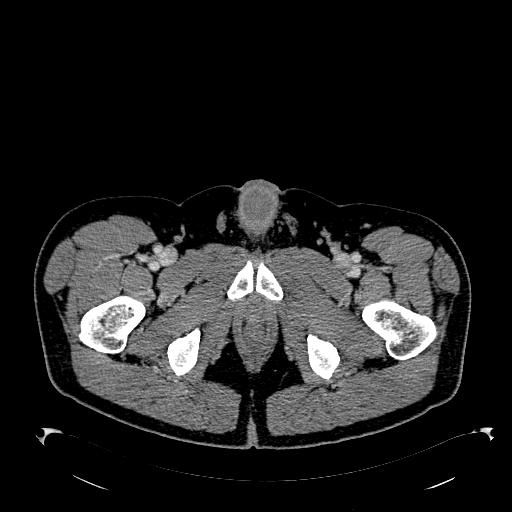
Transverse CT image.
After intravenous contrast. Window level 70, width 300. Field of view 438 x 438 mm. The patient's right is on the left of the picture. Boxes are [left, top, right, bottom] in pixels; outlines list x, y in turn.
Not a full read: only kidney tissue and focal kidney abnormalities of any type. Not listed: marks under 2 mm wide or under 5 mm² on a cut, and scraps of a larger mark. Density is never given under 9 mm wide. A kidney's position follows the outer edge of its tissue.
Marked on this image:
This slice is about 20 cm below the level of the kidneys and shows no kidney.